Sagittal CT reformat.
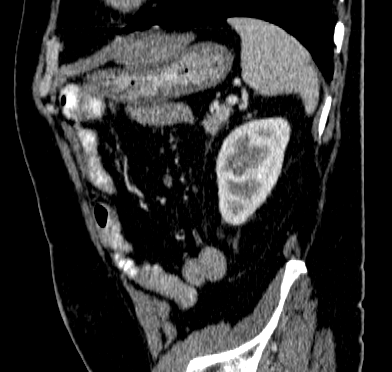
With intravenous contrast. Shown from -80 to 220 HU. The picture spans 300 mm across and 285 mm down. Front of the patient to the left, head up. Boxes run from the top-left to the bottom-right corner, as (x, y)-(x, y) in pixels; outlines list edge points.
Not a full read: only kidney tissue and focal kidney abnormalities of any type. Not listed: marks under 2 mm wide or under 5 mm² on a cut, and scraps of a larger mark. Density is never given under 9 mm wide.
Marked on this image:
The left renal parenchyma is at (214, 116)-(293, 227).
[{"finding": "abnormality", "kidney": "left", "site": "anterior part", "size": "12 x 10 mm", "density": "about 50 HU inside, darker than the nearby kidney tissue (about 95 HU)", "location": "(229, 164)-(246, 179)"}]